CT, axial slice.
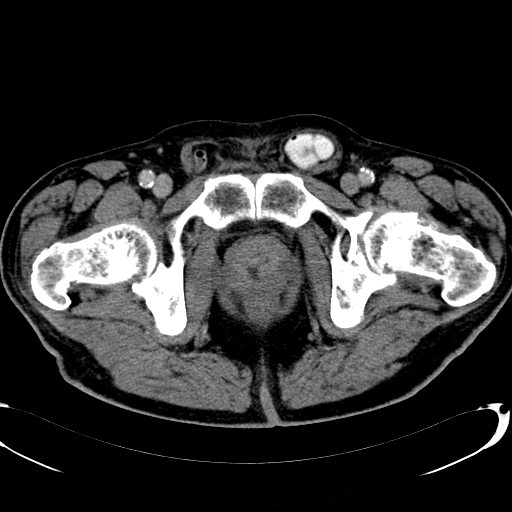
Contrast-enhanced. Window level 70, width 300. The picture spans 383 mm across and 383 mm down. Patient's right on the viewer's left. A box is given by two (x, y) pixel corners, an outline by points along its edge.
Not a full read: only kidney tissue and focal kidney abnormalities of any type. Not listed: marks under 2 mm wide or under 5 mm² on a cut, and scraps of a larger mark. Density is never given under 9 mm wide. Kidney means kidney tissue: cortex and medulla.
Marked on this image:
This slice is about 12 cm below the level of the kidneys and shows no kidney.